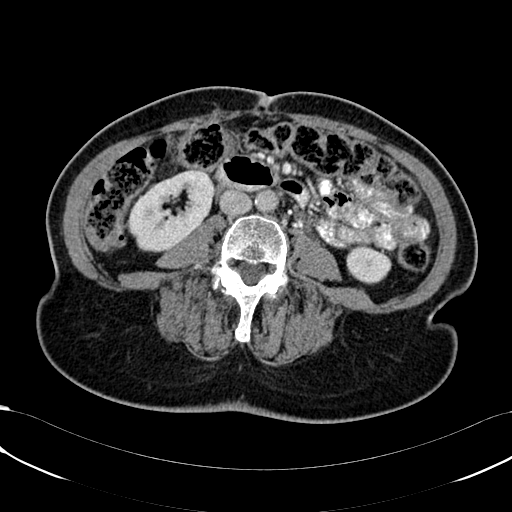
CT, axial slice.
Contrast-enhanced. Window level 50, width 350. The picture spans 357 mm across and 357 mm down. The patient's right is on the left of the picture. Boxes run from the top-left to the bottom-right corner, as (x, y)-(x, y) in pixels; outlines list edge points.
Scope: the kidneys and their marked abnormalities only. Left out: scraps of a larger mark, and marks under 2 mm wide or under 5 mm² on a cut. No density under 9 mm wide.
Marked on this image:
Right kidney tissue: outline (188, 171) (199, 171) (207, 173) (213, 181) (213, 200) (207, 217) (202, 220) (201, 224) (191, 234) (182, 238) (181, 240) (173, 244) (171, 247) (164, 248) (163, 250) (159, 251) (143, 250) (139, 245) (138, 240) (134, 237) (130, 230) (129, 218) (131, 211) (139, 199) (143, 195) (147, 194) (153, 186) (160, 184) (166, 179) (173, 178) (176, 175) (183, 174) (184, 172). Left kidney tissue: outline (359, 247) (371, 248) (374, 251) (381, 252) (382, 254) (386, 255) (387, 259) (390, 261) (390, 270) (383, 280) (378, 281) (377, 283) (364, 283) (363, 281) (359, 280) (351, 274) (349, 268) (347, 267) (347, 257) (349, 256) (351, 250), cut through its lower pole.
No focal abnormality is marked in either kidney on this image.